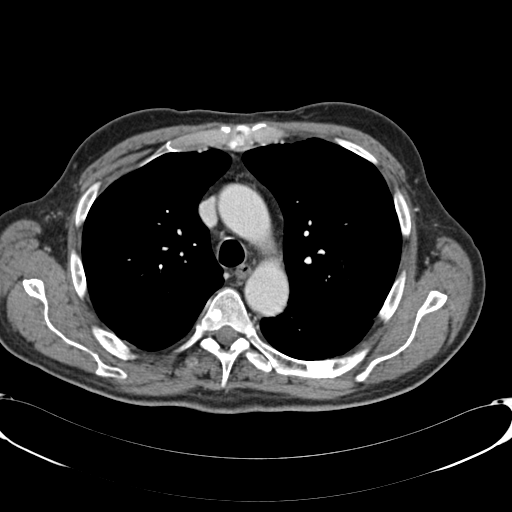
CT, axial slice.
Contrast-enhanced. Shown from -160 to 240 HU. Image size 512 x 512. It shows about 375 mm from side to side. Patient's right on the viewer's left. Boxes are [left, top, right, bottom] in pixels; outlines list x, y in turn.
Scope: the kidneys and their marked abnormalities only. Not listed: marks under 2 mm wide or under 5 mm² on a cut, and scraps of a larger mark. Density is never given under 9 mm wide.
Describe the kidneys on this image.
The slice lies above the level of the kidneys, by roughly 19 cm; no kidney tissue is cut.